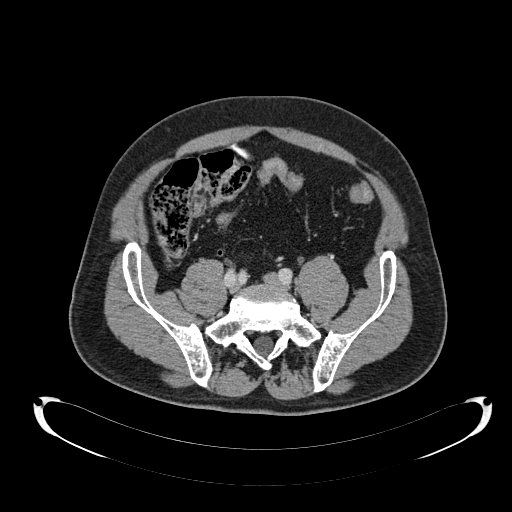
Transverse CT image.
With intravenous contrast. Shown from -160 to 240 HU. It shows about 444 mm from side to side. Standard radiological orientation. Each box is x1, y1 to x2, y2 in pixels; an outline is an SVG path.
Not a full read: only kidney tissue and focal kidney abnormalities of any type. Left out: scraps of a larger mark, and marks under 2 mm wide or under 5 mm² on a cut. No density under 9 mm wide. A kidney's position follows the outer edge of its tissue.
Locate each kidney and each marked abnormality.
No kidney is on this slice, which lies roughly 6 cm below the level of the kidneys.